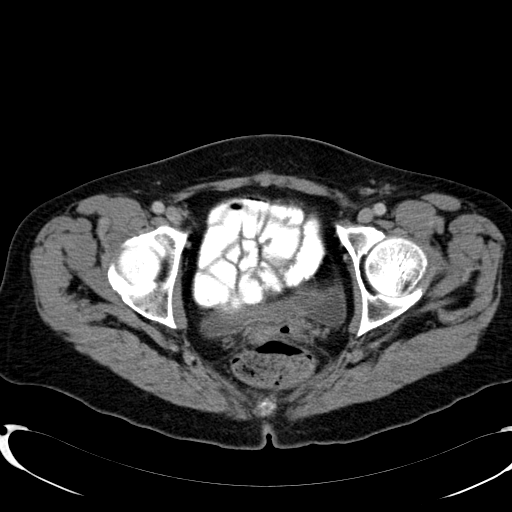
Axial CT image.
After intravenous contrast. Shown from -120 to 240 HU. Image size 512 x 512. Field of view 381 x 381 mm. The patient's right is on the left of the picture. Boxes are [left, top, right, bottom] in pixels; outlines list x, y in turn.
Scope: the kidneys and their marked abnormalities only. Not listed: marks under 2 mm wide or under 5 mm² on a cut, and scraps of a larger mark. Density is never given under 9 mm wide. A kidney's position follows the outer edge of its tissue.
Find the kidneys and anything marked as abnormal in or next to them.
The slice lies below the level of the kidneys, by about 15 cm; no kidney tissue is cut.